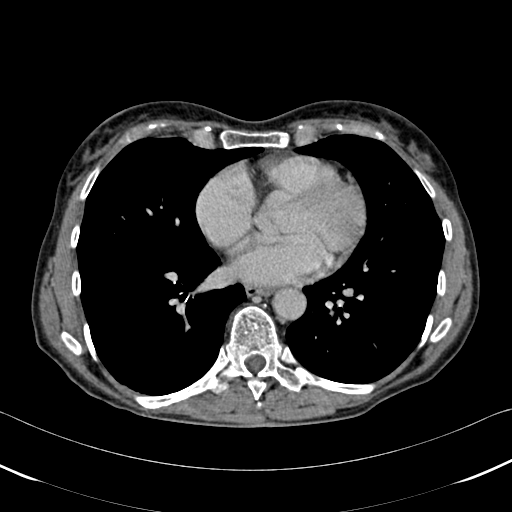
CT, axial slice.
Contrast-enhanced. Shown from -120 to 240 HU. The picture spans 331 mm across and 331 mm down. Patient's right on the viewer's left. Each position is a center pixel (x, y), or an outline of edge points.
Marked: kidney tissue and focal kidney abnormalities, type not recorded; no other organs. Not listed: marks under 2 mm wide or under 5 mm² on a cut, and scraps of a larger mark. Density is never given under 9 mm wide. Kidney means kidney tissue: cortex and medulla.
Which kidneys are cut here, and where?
The slice lies above the level of the kidneys, by roughly 10 cm; no kidney tissue is cut.
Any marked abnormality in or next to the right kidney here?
No.
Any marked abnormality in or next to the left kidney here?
No.